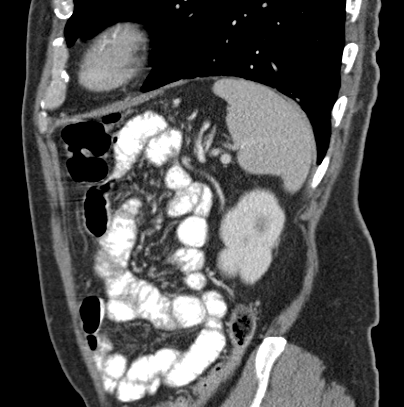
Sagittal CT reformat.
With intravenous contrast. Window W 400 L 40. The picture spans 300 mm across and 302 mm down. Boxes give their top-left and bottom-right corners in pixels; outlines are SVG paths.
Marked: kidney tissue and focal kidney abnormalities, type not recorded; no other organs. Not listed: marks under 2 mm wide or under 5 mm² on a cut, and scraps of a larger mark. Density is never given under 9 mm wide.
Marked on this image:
Left kidney tissue: x1=217 y1=190 x2=288 y2=286.
No focal abnormality is recorded in the left kidney on this cut.